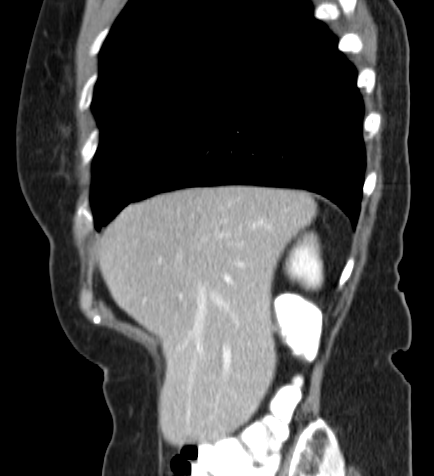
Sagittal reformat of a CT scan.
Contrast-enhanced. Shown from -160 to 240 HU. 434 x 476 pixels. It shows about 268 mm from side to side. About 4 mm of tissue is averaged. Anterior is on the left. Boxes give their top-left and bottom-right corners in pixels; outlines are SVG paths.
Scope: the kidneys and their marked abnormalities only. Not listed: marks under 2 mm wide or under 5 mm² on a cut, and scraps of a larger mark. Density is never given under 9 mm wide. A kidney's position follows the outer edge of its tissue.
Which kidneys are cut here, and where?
Right kidney tissue: outline M307 238L314 239L317 246V253L321 262L322 277L319 285L316 287H310L304 282L293 278L289 273V262L293 251Z.
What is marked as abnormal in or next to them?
No abnormality is recorded in the right kidney on this cut.